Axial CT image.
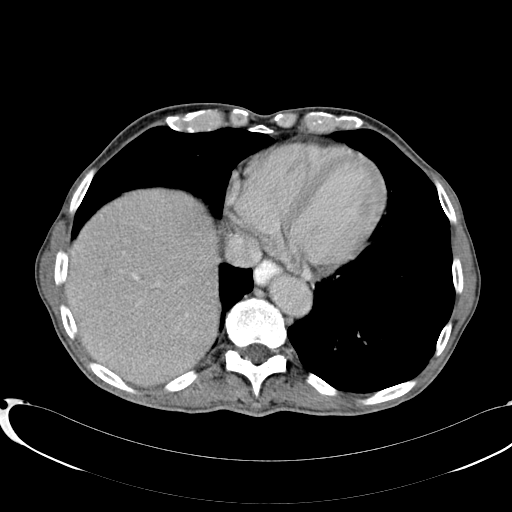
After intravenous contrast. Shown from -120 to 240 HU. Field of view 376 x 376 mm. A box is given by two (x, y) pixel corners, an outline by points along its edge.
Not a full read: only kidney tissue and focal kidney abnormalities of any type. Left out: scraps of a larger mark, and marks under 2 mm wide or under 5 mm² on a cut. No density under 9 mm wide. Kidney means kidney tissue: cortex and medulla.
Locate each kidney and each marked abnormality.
No kidney is on this slice, which lies roughly 4 cm above the level of the kidneys.